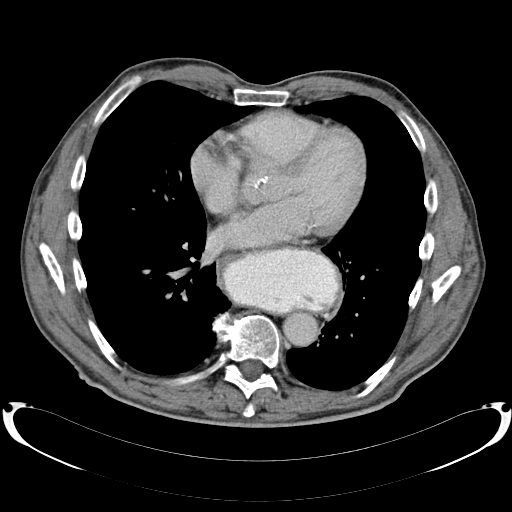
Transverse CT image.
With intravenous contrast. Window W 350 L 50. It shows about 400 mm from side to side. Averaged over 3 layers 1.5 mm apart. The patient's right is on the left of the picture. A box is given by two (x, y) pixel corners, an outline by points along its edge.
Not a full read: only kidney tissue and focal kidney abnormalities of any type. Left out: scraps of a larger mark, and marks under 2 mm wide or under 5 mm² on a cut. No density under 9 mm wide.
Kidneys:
No kidney is on this slice, which lies roughly 5 cm above the level of the kidneys.